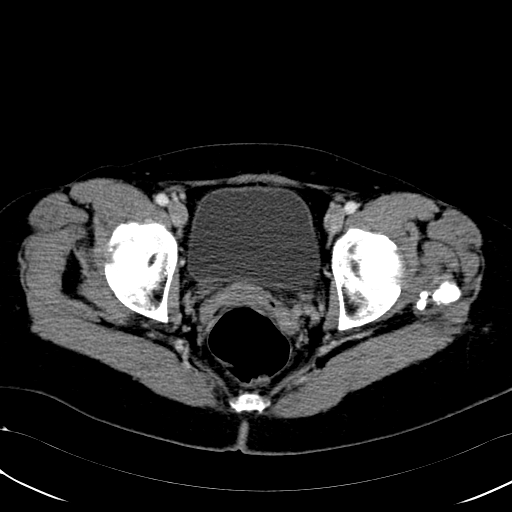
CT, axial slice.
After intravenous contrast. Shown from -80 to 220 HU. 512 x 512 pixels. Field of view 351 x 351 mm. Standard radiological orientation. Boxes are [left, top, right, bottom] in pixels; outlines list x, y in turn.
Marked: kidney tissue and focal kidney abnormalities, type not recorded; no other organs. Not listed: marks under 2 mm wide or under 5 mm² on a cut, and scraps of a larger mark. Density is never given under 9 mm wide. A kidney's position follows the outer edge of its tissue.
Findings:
No kidney is on this slice, which lies about 16 cm below the level of the kidneys.